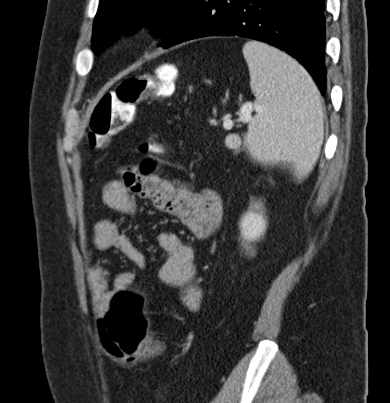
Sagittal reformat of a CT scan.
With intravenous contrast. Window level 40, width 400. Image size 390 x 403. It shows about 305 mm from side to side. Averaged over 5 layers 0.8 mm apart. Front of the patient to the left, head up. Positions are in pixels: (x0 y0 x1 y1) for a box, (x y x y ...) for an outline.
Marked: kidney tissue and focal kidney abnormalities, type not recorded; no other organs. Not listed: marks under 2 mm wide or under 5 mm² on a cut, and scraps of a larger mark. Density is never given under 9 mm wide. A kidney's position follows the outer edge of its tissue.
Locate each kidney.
The left renal parenchyma is at (238 205 269 246).
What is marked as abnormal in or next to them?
The left kidney shows no marked lesion here.